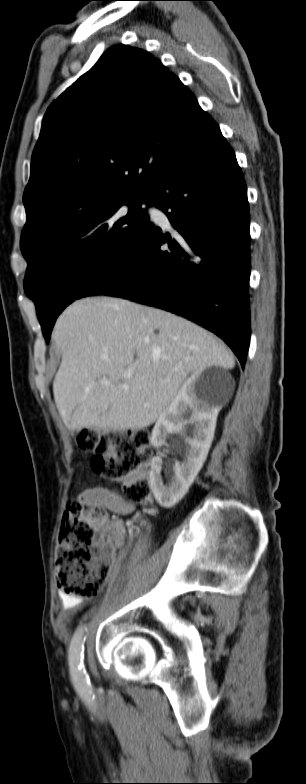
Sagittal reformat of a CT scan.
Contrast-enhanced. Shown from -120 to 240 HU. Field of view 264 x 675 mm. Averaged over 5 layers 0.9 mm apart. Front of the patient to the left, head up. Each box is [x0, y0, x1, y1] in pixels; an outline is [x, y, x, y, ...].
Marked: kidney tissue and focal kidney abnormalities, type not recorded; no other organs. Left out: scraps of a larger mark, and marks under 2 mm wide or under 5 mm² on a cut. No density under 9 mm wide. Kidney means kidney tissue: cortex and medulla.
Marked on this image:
Right kidney tissue: outline [202, 367, 205, 368, 194, 384, 194, 392, 201, 404, 210, 404, 213, 407, 220, 407, 220, 412, 217, 419, 217, 426, 214, 431, 212, 445, 208, 457, 205, 460, 203, 468, 198, 473, 194, 484, 190, 487, 188, 492, 174, 507, 161, 507, 154, 499, 148, 484, 150, 461, 152, 457, 162, 457, 161, 477, 164, 482, 167, 482, 174, 474, 175, 463, 181, 462, 183, 460, 184, 451, 187, 446, 185, 438, 190, 433, 192, 428, 189, 425, 188, 425, 182, 433, 172, 434, 167, 439, 166, 443, 160, 448, 154, 448, 150, 443, 152, 430, 157, 418, 177, 394, 181, 386, 190, 375].
[{"finding": "focal lesion", "kidney": "right", "site": "posterior upper third", "size": "38 by 33 mm", "density": "average density 5 HU, near water density", "location": "outline [213, 365, 227, 369, 236, 382, 235, 388, 228, 402, 223, 407, 212, 407, 209, 404, 199, 404, 200, 402, 196, 398, 193, 391, 194, 383, 202, 371]"}]